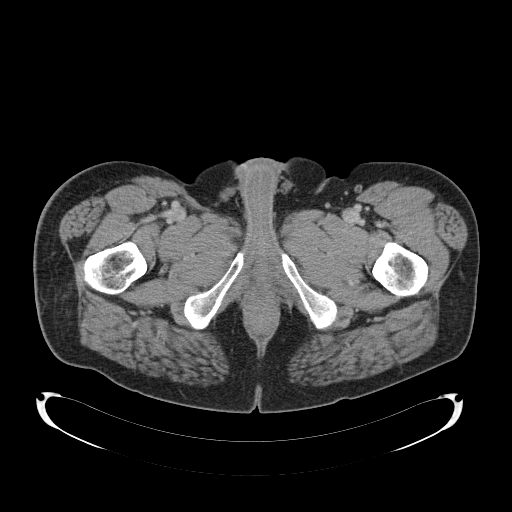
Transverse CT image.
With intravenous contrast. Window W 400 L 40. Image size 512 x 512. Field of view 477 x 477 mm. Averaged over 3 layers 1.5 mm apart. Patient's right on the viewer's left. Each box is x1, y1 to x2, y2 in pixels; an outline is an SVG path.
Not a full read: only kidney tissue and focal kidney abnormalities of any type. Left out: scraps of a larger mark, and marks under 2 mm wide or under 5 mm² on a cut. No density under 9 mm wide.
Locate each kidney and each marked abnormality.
This slice is about 26 cm below the level of the kidneys and shows no kidney.